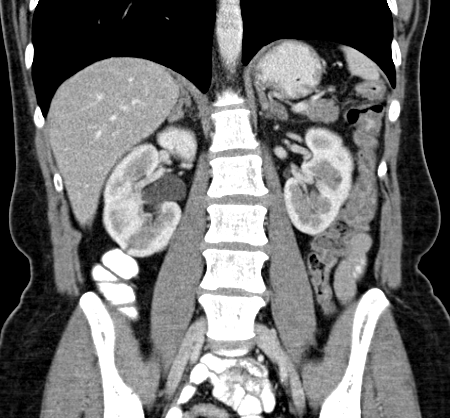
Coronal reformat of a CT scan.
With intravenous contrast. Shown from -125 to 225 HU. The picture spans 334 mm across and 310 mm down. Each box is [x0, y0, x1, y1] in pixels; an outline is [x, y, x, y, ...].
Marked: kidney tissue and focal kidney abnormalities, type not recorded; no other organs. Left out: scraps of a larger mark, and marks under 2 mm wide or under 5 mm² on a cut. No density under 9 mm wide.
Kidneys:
Right kidney [102, 127, 198, 259]. Left kidney [282, 127, 354, 236].
No focal abnormality is marked in either kidney on this image.